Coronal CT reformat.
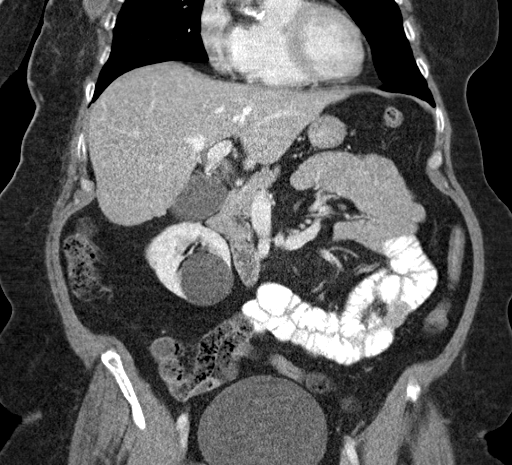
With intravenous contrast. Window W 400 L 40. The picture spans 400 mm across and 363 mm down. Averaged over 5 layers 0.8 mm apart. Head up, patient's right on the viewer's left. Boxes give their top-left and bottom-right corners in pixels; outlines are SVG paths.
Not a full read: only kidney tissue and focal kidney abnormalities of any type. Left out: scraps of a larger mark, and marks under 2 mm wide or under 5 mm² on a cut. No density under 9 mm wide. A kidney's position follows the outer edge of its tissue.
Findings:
Right kidney tissue: outline M183 223H196L217 233L228 245L231 256L232 272L221 259L210 254V251L201 240L193 241L183 252L182 258L184 262L182 261L180 263L182 264L180 272V283L184 296L183 298L175 294L163 283L150 264L147 257V251L151 243L165 230Z. No left kidney on this image.
Focal abnormality of the right kidney, at x1=152 y1=260 x2=158 y2=267; under 5 mm on this cut. Focal abnormality of the right kidney, medial part, 42 by 41 mm, outline M195 253H210L224 260L232 274L233 283L231 289L223 299L209 306H198L192 303L184 297L181 290V267L184 261Z; attenuation near 10 HU, near water density.
Summary: two marked focal abnormalities.